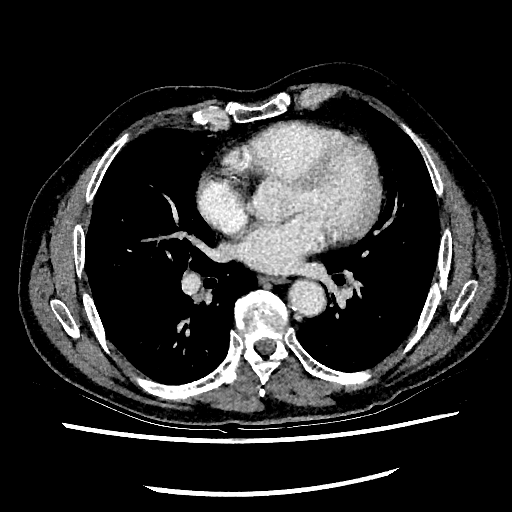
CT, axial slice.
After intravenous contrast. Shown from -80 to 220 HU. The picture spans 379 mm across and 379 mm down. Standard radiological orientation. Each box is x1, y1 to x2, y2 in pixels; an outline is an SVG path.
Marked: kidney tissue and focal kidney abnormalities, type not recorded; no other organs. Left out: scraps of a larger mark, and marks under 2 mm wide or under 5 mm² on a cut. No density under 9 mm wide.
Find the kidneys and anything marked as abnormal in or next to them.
The slice lies above the level of the kidneys, by about 13 cm; no kidney tissue is cut.